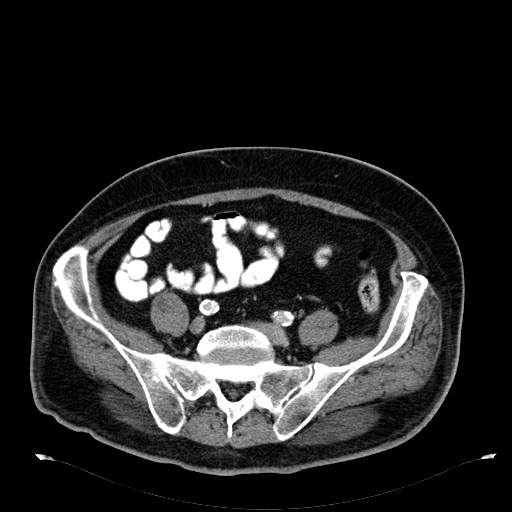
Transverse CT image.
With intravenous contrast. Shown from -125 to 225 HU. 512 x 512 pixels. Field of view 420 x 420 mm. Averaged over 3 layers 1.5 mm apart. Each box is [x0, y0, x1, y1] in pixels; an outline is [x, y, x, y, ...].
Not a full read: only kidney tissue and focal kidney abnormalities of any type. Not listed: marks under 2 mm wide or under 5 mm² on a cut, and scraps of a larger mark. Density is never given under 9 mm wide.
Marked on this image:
The slice lies below the level of the kidneys, by about 9 cm; no kidney tissue is cut.